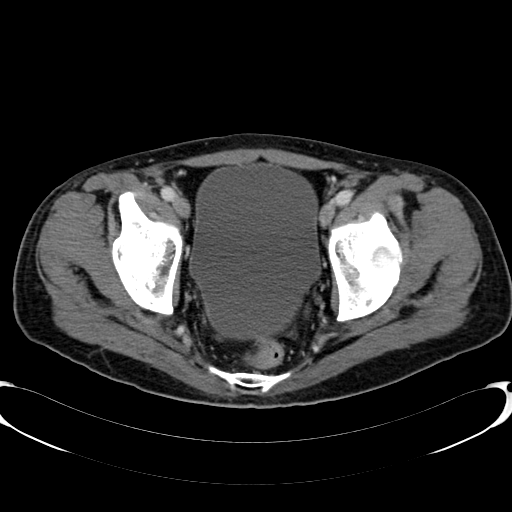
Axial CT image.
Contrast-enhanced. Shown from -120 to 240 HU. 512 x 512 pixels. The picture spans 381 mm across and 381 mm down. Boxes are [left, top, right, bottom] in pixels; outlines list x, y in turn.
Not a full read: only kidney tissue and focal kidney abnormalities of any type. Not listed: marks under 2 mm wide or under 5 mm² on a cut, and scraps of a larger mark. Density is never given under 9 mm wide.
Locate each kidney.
This slice is about 16 cm below the level of the kidneys and shows no kidney.
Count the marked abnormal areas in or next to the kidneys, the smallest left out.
None.